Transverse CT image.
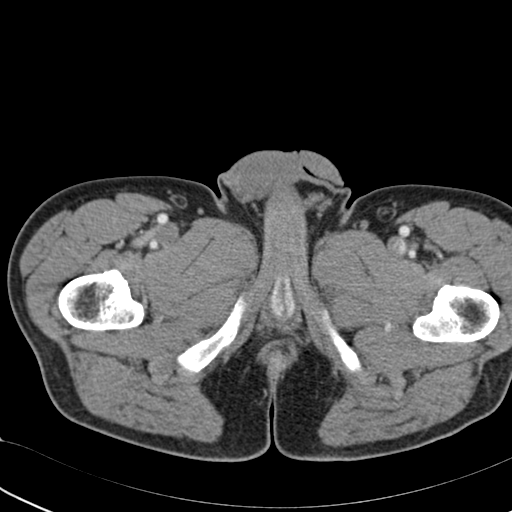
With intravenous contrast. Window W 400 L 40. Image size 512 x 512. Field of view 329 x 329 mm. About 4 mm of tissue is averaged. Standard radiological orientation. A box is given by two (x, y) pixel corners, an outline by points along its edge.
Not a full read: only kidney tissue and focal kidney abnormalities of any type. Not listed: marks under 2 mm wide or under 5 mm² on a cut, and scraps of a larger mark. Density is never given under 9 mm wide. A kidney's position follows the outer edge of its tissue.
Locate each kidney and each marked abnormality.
The slice lies below the level of the kidney, by about 24 cm; no kidney tissue is cut.